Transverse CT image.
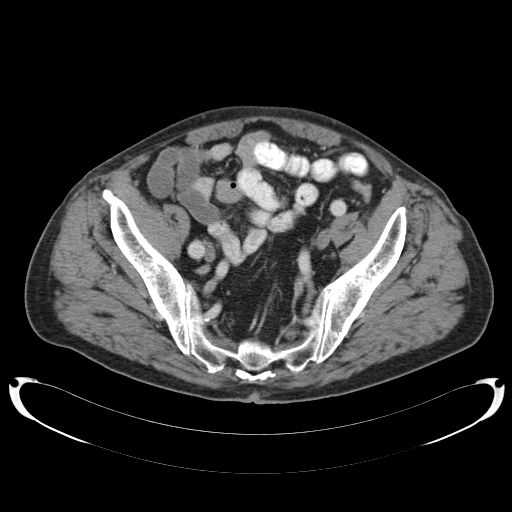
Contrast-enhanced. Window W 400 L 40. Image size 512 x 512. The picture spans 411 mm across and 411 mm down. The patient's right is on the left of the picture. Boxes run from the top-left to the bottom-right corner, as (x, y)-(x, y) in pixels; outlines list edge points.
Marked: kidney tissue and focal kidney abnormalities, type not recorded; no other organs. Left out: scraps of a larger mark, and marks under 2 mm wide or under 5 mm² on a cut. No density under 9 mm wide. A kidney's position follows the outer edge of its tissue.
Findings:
No kidney is on this slice, which lies roughly 9 cm below the level of the kidneys.